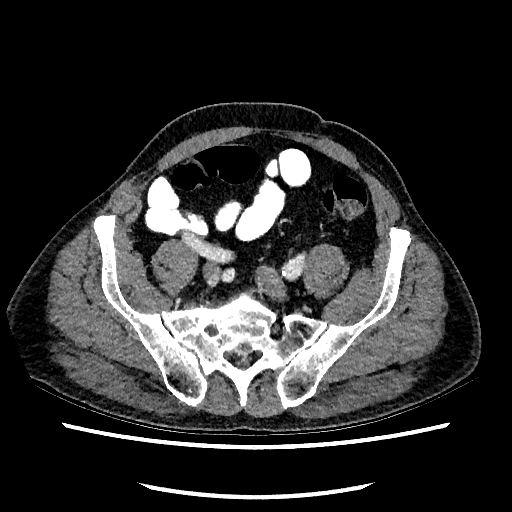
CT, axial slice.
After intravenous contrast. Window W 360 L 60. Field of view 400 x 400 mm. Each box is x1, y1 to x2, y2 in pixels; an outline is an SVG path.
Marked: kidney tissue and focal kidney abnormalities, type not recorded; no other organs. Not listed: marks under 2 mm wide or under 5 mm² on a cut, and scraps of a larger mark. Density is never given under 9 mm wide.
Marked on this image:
This slice is about 9 cm below the level of the kidneys and shows no kidney.